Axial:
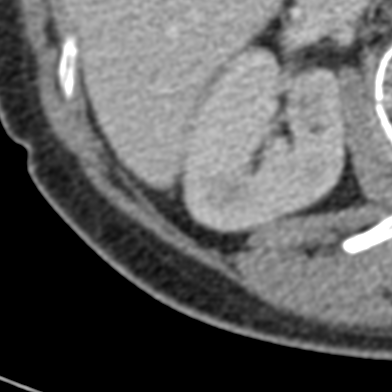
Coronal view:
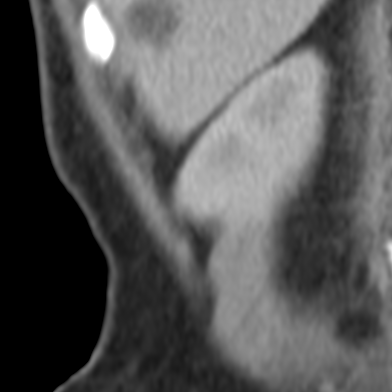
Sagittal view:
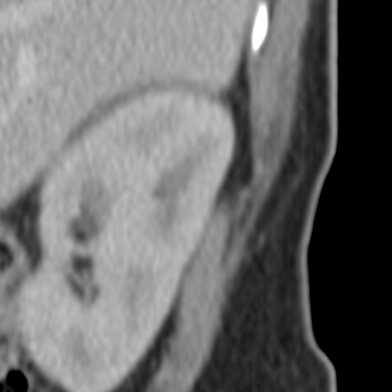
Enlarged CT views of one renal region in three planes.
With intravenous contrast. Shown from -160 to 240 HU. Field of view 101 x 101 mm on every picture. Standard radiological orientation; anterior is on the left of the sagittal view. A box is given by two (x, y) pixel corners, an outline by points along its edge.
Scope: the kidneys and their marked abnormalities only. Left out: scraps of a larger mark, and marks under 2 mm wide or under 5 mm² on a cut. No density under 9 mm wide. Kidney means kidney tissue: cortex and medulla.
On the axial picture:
Right kidney tissue: outline (250, 49) (262, 49) (268, 52) (278, 62) (283, 72) (328, 69) (334, 77) (338, 76) (339, 91) (342, 96) (344, 167) (338, 185) (321, 202) (288, 217) (280, 217) (271, 223) (265, 223) (255, 229) (214, 232) (209, 226) (198, 223) (185, 210) (185, 202) (182, 198) (182, 155) (185, 151) (191, 122) (214, 79).
No focal abnormality is marked in the right kidney on this image.
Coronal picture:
Right kidney tissue: outline (305, 47) (315, 50) (321, 59) (327, 76) (327, 96) (322, 105) (321, 130) (315, 159) (302, 171) (296, 182) (294, 195) (271, 214) (263, 217) (258, 224) (251, 227) (204, 227) (181, 215) (175, 204) (174, 187) (188, 153) (240, 87) (253, 80) (263, 70).
The right kidney shows no marked abnormality here.
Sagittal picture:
Right kidney tissue: outline (152, 91) (198, 91) (218, 99) (229, 111) (234, 123) (235, 142) (231, 162) (221, 182) (217, 199) (206, 217) (200, 235) (199, 249) (186, 269) (171, 307) (143, 358) (110, 391) (68, 391) (48, 377) (33, 359) (23, 335) (23, 326) (18, 313) (27, 276) (42, 258) (42, 240) (39, 226) (43, 213) (45, 181) (52, 169) (90, 124) (102, 119) (121, 105).
No abnormality is recorded in the right kidney on this cut.